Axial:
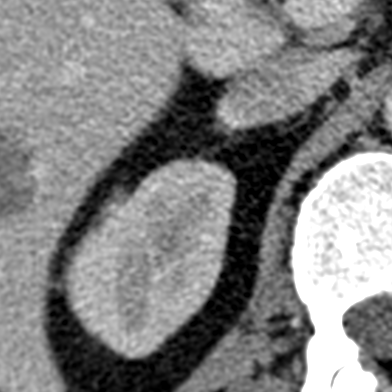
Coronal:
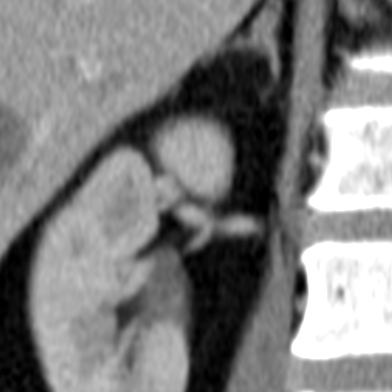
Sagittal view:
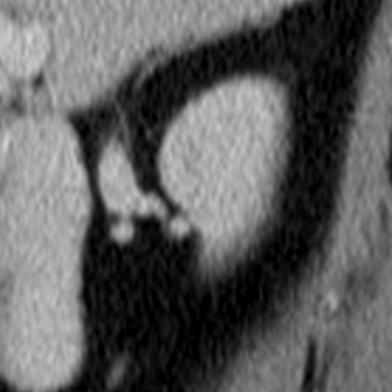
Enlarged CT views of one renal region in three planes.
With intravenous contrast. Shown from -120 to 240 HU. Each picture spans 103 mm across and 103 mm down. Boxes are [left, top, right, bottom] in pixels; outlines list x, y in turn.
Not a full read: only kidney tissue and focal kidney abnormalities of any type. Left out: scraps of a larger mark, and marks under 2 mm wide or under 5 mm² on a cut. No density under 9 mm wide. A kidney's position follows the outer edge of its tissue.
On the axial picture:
The right renal parenchyma is at [66, 157, 238, 362], cut through its upper pole.
No focal abnormality is marked in the right kidney on this image.
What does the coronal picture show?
Right kidney [28, 116, 233, 391] (partly outside the picture).
The right kidney shows no marked abnormality here.
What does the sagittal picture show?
Right kidney tissue: [157, 73, 286, 265].
No focal abnormality is marked in the right kidney on this image.